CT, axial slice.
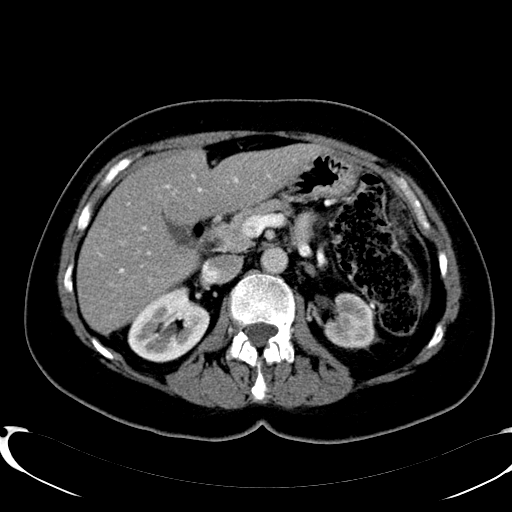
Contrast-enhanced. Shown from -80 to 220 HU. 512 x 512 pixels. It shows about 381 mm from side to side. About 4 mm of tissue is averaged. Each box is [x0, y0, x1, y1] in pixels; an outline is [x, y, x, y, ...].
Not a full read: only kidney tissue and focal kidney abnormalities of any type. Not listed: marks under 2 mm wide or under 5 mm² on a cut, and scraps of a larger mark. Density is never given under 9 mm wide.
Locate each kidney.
Right kidney [127, 286, 212, 365]. Left kidney tissue: [322, 291, 377, 350]; the slice crosses its mid portion.
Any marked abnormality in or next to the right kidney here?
No. The right kidney shows no marked focal lesion here.
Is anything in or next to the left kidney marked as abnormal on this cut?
No. The left kidney shows no marked focal lesion here.